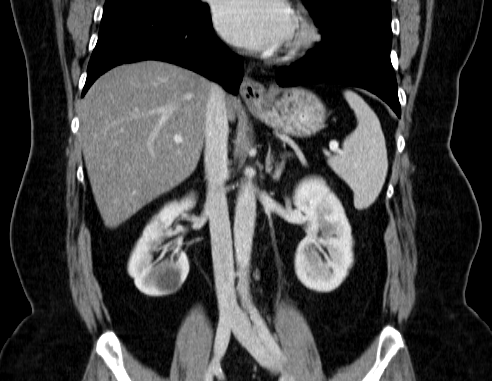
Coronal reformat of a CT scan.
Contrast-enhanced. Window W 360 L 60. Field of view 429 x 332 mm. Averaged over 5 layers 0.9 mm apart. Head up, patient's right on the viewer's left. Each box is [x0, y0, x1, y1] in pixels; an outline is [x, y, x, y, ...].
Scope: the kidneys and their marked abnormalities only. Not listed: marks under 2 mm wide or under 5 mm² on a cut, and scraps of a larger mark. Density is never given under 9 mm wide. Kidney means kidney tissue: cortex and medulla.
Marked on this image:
Right kidney tissue: outline [188, 196, 193, 198, 193, 206, 188, 211, 174, 219, 168, 233, 161, 243, 160, 248, 152, 253, 152, 260, 154, 263, 164, 258, 168, 258, 175, 251, 180, 250, 185, 252, 189, 262, 188, 275, 182, 282, 181, 273, 175, 267, 155, 267, 154, 268, 156, 271, 159, 272, 156, 284, 166, 296, 148, 296, 140, 291, 129, 273, 128, 265, 131, 254, 134, 250, 137, 241, 146, 229, 146, 226, 160, 210, 168, 203, 180, 201]. The left renal parenchyma is at [291, 175, 355, 295].
| Finding and side | Description | Size on this cut | Attenuation | Position |
|---|---|---|---|---|
| focal abnormality, right kidney | medial lower pole | 30 x 24 mm | average density 20 HU, lower than the kidney tissue beside it (about 100 HU) | outline [160, 266, 176, 267, 181, 272, 182, 285, 176, 293, 174, 294, 164, 294, 156, 285, 157, 276, 159, 274, 153, 267, 159, 267] |
No focal abnormality is marked in the left kidney on this image.